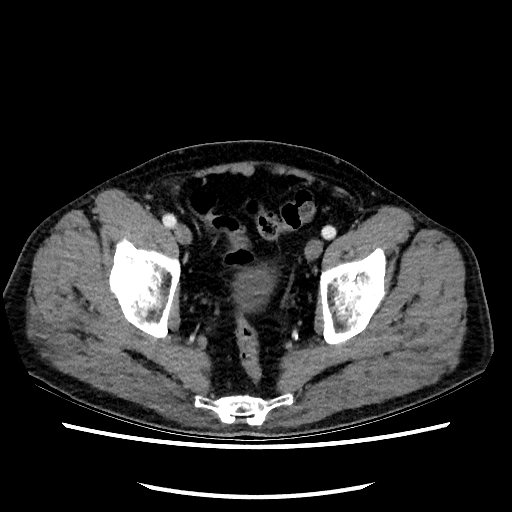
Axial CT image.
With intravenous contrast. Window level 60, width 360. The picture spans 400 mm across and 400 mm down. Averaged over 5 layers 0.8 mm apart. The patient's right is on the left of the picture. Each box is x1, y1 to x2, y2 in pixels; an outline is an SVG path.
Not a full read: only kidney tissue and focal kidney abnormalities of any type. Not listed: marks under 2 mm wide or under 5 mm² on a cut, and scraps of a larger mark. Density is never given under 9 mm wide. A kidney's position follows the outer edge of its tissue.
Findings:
The slice lies below the level of the kidneys, by about 15 cm; no kidney tissue is cut.